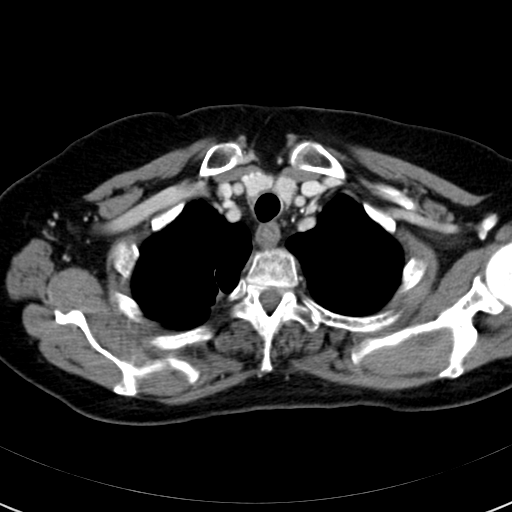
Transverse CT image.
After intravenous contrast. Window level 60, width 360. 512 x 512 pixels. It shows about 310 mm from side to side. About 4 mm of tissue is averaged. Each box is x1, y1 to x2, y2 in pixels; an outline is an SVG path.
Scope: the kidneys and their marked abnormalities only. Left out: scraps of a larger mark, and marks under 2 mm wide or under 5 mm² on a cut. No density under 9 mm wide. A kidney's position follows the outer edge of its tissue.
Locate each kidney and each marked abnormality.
The slice lies above the level of the kidneys, by about 22 cm; no kidney tissue is cut.